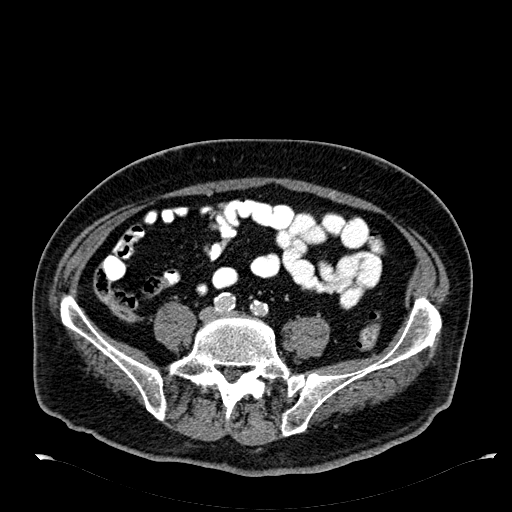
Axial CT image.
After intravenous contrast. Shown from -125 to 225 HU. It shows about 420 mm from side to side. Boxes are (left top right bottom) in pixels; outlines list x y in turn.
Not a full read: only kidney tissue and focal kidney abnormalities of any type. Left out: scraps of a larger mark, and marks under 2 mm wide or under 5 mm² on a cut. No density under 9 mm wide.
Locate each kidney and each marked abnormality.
No kidney is on this slice, which lies about 7 cm below the level of the kidneys.